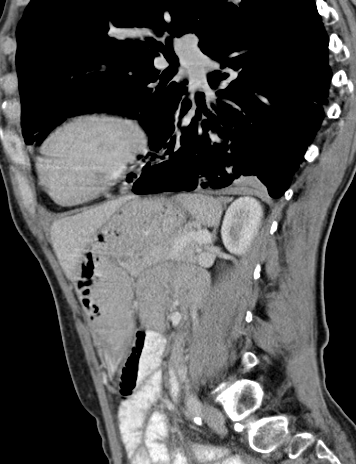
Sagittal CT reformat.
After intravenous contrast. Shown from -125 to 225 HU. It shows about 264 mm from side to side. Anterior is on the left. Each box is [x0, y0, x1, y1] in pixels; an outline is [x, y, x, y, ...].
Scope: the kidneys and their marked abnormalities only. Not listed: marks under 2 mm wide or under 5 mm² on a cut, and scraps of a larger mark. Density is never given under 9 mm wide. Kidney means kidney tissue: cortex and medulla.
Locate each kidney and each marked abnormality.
The left renal parenchyma is at [219, 194, 264, 256].
No focal abnormality is marked in the left kidney on this image.